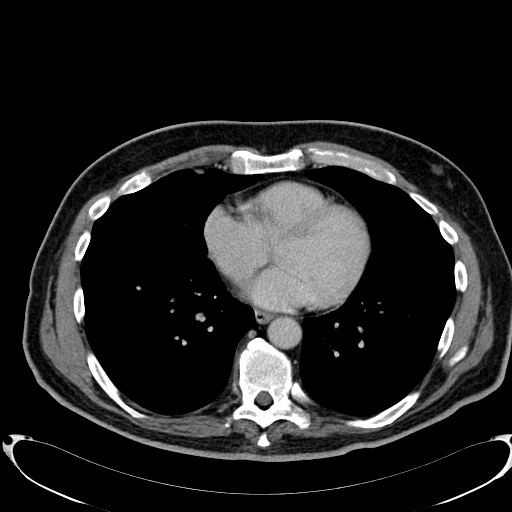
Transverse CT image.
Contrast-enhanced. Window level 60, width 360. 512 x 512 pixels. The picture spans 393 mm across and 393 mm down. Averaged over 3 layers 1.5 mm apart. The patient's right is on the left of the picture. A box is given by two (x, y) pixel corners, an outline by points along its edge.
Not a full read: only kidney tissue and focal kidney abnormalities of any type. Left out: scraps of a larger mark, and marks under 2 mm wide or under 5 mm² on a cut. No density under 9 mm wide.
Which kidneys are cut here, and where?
This slice is about 12 cm above the level of the kidneys and shows no kidney.
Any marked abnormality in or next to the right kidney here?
No.
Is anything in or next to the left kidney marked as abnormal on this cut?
No.